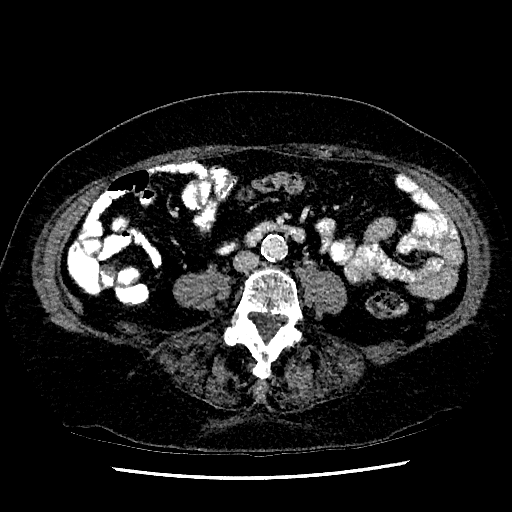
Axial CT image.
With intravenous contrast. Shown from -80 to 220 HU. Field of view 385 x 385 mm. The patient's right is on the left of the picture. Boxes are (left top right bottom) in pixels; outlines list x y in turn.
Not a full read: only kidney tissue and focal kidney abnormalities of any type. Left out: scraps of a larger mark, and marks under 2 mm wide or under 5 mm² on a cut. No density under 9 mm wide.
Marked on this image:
The slice lies below the level of the kidneys, by less than 3 cm; no kidney tissue is cut.